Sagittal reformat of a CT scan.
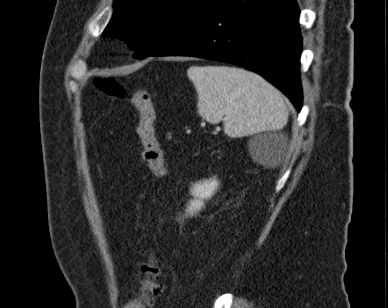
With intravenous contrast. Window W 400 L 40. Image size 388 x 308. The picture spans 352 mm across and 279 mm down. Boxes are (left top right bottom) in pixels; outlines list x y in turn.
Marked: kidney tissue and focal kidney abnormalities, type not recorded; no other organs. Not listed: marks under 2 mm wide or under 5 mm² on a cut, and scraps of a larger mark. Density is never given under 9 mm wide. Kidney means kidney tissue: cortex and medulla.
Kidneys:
Left kidney (185 177 219 214).
The left kidney has a lesion of 37 mm, outline (268 130 277 130 278 133 285 134 288 138 288 143 290 146 288 158 280 165 275 167 265 167 258 162 254 161 250 152 250 140 254 137 254 134); separate from the kidney tissue on this cut, joined to it elsewhere; attenuation near 0 HU, close to water in density.